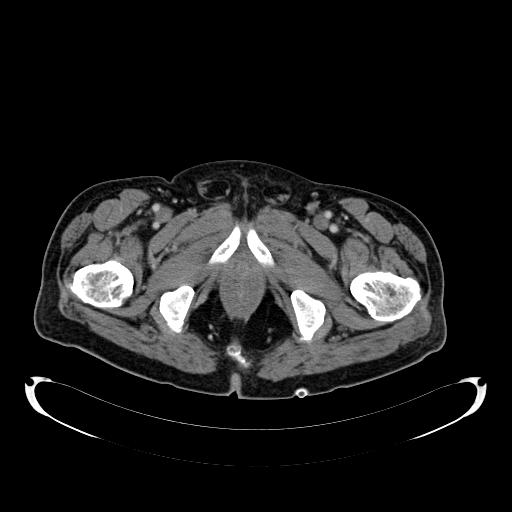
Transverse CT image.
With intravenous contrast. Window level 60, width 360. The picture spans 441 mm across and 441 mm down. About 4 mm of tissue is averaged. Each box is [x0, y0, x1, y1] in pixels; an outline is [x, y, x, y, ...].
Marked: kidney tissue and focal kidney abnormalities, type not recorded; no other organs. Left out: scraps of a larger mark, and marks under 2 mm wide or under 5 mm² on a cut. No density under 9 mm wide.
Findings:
The slice lies below the level of the kidneys, by about 16 cm; no kidney tissue is cut.